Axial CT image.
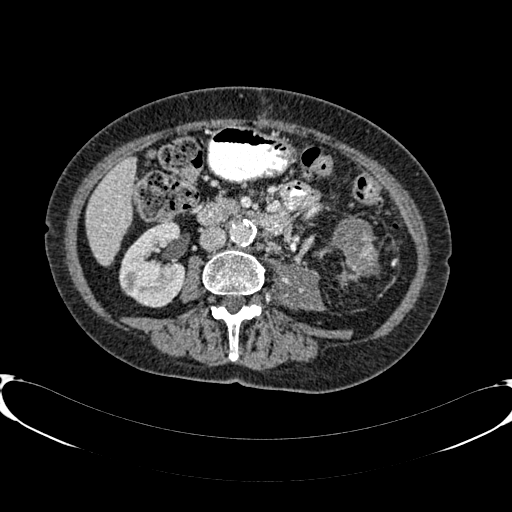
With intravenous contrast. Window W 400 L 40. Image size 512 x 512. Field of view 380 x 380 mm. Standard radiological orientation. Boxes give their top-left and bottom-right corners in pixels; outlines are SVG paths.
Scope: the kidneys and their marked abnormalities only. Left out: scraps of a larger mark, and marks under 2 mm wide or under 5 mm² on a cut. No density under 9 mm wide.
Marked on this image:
The right renal parenchyma is at x1=117 y1=222 x2=187 y2=311; the slice crosses its interpolar region. The left renal fossa holds no kidney.
| Finding | Site and notes | Size | Density | Location |
|---|---|---|---|---|
| focal lesion, right kidney | lateral part | 12 by 6 mm | - | x1=125 y1=271 x2=134 y2=289 |